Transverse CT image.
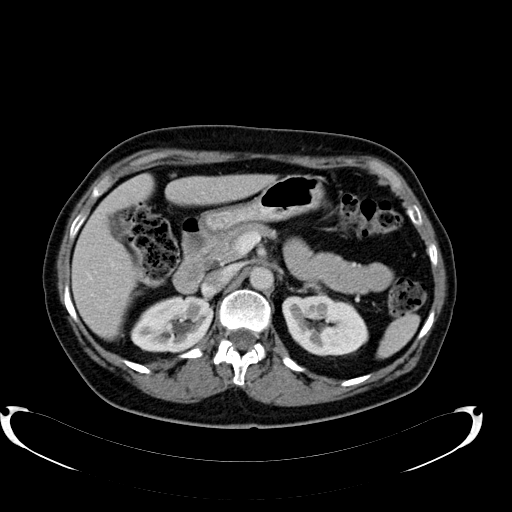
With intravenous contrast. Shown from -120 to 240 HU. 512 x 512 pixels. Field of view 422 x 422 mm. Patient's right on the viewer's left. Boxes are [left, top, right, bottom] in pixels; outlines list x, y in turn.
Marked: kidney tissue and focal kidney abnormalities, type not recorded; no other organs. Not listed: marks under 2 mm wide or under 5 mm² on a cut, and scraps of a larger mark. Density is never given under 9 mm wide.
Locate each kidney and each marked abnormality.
Right kidney [130, 295, 216, 354], at the level of its mid portion. Left kidney [281, 293, 370, 357].
No focal abnormality is marked in either kidney on this image.